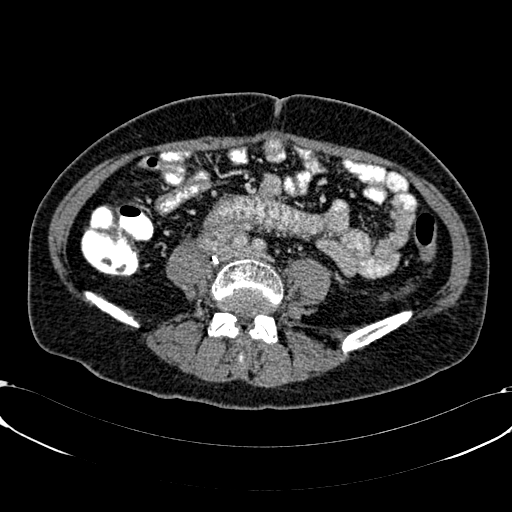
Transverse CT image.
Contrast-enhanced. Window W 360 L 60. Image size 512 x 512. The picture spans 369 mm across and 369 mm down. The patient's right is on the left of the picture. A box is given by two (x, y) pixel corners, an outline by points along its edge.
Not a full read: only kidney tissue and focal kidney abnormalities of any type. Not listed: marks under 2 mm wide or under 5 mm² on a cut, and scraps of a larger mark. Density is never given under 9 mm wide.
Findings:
No kidney is on this slice, which lies about 3 cm below the level of the kidneys.